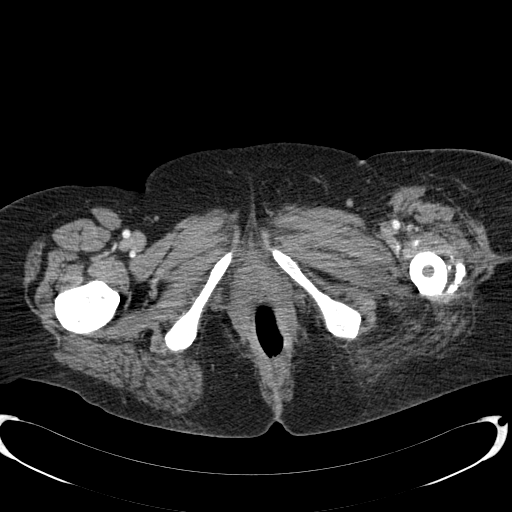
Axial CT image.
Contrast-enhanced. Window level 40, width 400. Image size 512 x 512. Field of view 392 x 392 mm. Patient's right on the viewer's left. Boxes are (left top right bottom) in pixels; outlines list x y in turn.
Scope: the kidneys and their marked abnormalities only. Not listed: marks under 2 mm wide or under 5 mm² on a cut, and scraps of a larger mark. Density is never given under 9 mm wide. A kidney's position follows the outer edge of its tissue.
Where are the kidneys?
The slice lies below the level of the kidneys, by roughly 24 cm; no kidney tissue is cut.
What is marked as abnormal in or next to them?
None.